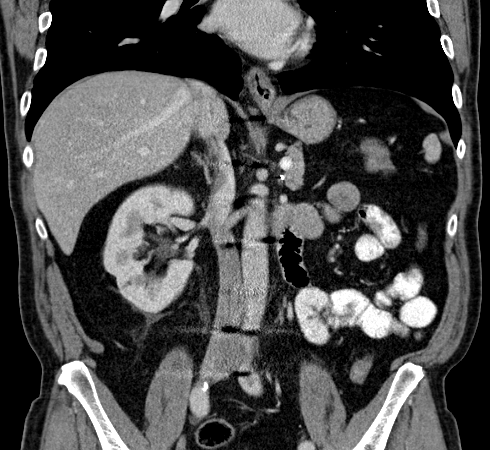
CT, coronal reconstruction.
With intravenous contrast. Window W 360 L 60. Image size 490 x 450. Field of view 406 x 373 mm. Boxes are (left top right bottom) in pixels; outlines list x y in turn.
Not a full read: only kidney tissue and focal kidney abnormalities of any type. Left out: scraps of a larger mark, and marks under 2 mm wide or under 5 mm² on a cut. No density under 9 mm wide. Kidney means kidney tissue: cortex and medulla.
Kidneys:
Right kidney tissue: (101 184 194 315). The left kidney is absent.
Right renal focal abnormality, at (126 281 132 286); only its edge is cut here.